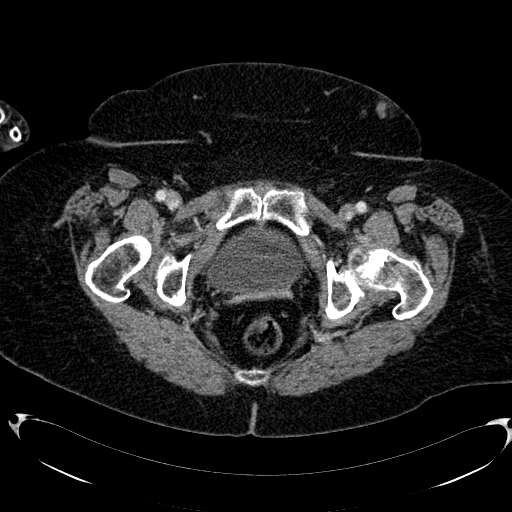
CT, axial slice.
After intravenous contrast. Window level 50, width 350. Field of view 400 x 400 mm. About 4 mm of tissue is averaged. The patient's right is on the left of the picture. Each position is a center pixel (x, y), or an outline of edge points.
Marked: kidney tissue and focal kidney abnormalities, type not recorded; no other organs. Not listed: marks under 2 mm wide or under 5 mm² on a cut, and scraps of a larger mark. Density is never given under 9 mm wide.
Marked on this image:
This slice is about 15 cm below the level of the kidneys and shows no kidney.